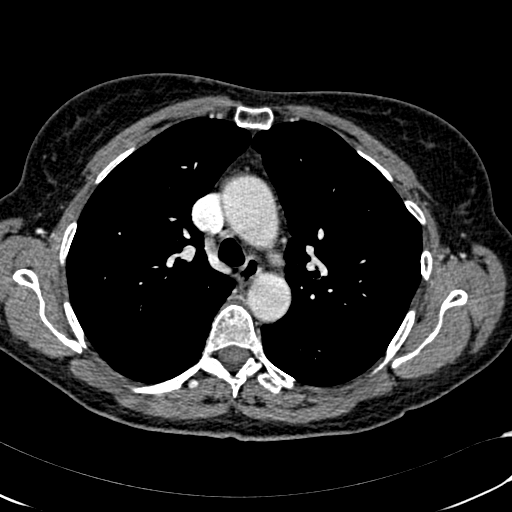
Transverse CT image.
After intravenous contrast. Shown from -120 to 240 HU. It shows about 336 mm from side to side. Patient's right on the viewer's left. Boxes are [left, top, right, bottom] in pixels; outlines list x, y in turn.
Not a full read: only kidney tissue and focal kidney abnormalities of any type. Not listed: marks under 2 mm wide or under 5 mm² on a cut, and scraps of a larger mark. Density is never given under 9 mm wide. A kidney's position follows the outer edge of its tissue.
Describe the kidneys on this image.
This slice is roughly 18 cm above the level of the kidneys and shows no kidney.